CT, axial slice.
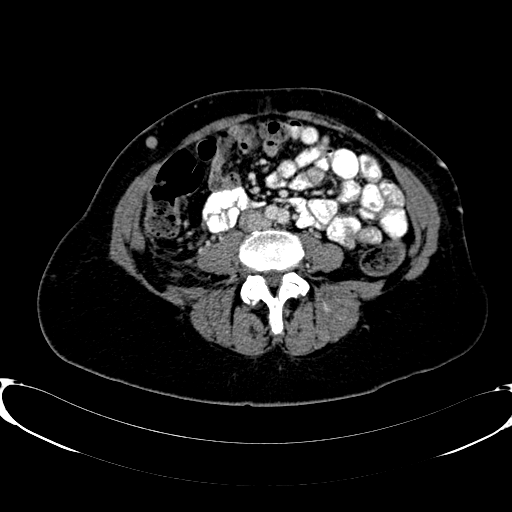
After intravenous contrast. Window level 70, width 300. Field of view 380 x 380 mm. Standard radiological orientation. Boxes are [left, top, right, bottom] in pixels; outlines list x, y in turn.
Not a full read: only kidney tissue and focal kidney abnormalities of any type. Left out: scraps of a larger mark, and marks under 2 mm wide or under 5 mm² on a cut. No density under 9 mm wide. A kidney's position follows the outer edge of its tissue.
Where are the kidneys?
No kidney is on this slice, which lies less than 3 cm below the level of the kidneys.
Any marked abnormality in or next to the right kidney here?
No.
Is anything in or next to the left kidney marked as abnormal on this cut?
No.